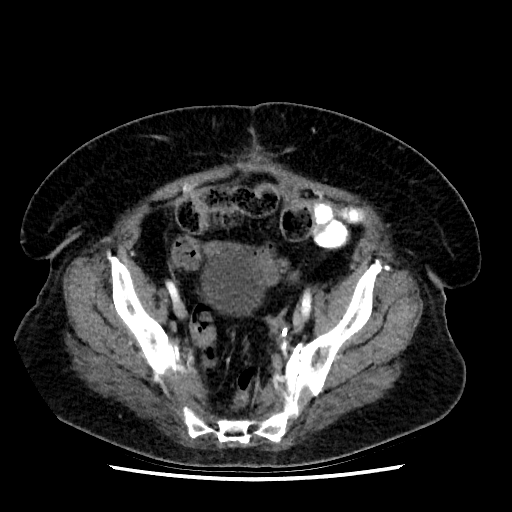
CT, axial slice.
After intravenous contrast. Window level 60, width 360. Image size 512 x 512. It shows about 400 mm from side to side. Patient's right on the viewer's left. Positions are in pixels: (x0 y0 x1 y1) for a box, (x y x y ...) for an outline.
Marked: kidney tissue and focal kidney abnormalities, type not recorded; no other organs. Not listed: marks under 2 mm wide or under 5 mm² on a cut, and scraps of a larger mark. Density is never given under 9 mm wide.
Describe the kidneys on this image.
The slice lies below the level of the kidneys, by about 9 cm; no kidney tissue is cut.